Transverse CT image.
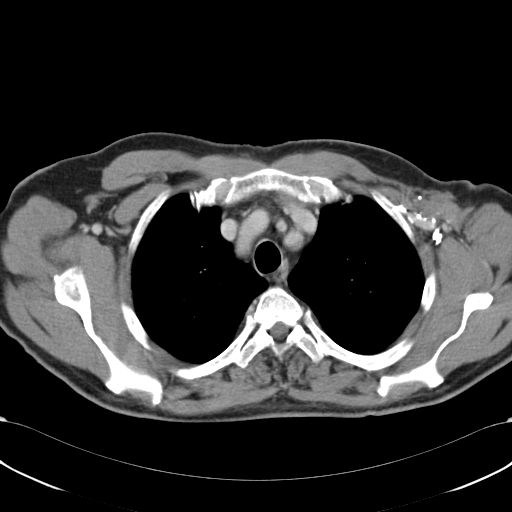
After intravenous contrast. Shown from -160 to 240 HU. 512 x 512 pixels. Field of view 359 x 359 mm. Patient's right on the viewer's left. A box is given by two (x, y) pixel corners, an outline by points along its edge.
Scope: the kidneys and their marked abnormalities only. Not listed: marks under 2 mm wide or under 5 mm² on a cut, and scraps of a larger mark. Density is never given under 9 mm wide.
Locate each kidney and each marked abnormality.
No kidney is on this slice, which lies roughly 24 cm above the level of the kidneys.